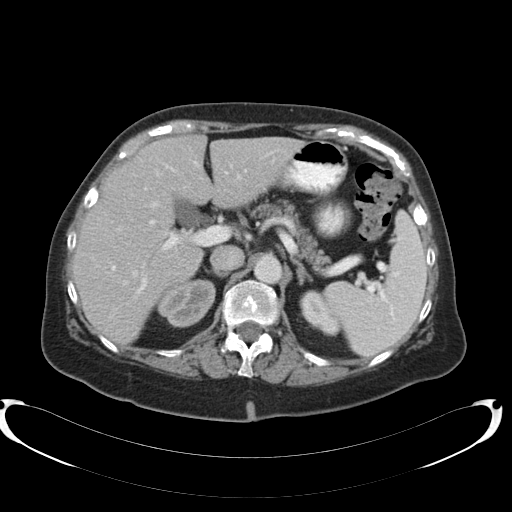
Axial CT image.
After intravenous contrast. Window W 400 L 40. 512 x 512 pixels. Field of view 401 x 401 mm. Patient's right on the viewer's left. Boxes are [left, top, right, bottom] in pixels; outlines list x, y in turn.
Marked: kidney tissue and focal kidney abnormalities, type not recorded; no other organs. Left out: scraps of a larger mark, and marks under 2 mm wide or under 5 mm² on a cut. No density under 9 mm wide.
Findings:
Right kidney [156, 278, 217, 329]; the slice crosses its upper pole. Left kidney tissue: [298, 289, 340, 338], at the level of its upper pole.
No abnormality is recorded in either kidney on this cut.